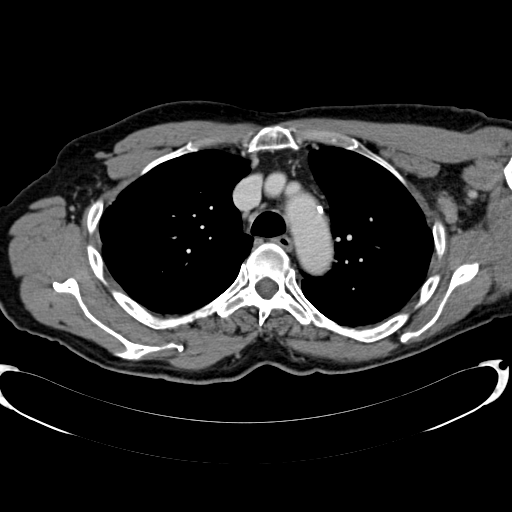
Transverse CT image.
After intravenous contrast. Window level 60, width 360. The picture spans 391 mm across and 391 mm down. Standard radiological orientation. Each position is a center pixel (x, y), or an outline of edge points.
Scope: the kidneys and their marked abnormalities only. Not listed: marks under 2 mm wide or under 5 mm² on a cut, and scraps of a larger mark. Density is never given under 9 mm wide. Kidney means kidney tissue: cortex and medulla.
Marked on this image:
No kidney is on this slice, which lies roughly 22 cm above the level of the kidneys.